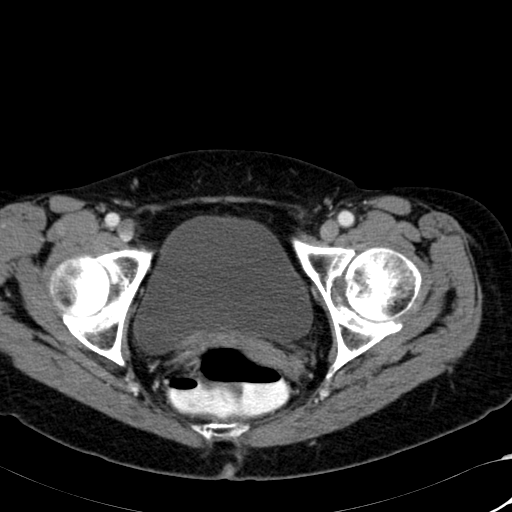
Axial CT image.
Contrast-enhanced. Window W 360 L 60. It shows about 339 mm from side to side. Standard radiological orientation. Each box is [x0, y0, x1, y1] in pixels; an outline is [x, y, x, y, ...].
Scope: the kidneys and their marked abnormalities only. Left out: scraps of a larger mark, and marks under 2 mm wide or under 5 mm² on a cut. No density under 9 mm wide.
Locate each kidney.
This slice is about 16 cm below the level of the kidney and shows no kidney.
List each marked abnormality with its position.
None.